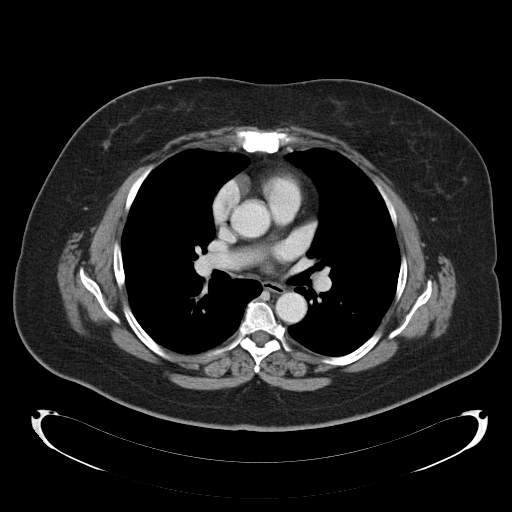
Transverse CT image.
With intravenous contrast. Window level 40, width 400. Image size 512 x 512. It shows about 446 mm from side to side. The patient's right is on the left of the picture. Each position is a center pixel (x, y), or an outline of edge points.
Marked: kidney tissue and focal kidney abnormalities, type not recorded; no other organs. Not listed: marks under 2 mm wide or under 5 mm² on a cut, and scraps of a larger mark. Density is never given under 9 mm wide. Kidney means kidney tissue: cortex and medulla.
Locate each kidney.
This slice is roughly 15 cm above the level of the kidneys and shows no kidney.
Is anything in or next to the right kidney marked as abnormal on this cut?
No.
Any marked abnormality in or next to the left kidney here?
No.